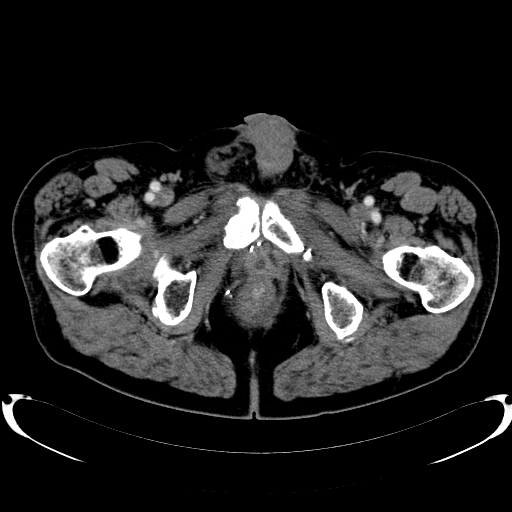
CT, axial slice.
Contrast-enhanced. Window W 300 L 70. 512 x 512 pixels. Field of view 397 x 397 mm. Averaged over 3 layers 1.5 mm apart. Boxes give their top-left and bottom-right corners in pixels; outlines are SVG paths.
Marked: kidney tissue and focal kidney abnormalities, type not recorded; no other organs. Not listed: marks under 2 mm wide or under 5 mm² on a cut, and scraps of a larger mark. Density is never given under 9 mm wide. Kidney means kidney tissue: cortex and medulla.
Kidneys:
The slice lies below the level of the kidneys, by roughly 20 cm; no kidney tissue is cut.